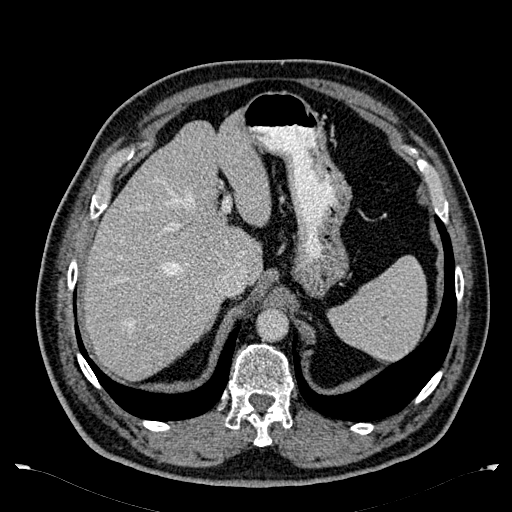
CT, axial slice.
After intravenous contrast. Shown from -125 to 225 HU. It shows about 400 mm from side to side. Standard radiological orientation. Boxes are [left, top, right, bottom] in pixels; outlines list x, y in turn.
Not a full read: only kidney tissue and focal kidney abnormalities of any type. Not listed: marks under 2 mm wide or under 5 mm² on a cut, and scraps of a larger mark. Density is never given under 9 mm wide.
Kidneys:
No kidney is on this slice, which lies less than 3 cm above the level of the kidneys.